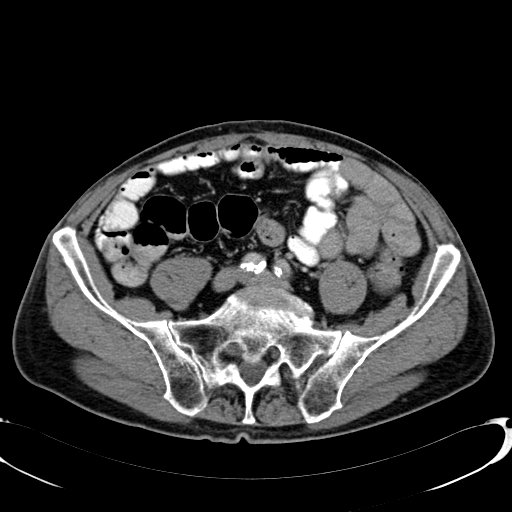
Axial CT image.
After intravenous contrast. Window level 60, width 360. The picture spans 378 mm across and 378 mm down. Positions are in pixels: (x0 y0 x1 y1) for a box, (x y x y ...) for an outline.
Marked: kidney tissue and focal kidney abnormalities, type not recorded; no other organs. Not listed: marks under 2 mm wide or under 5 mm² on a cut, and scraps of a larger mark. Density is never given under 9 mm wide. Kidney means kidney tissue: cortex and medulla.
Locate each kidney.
This slice is about 3 cm below the level of the kidneys and shows no kidney.
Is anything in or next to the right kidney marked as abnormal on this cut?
No.
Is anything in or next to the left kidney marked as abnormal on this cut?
No.